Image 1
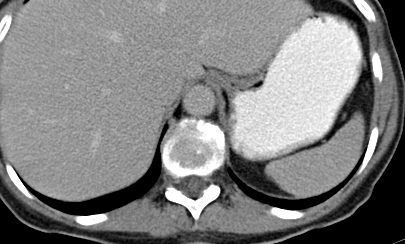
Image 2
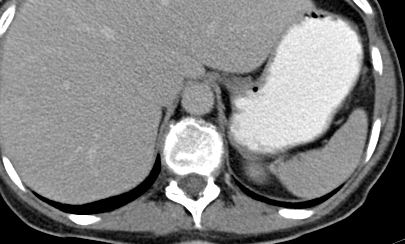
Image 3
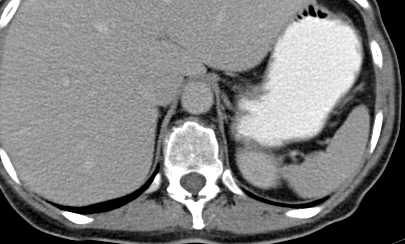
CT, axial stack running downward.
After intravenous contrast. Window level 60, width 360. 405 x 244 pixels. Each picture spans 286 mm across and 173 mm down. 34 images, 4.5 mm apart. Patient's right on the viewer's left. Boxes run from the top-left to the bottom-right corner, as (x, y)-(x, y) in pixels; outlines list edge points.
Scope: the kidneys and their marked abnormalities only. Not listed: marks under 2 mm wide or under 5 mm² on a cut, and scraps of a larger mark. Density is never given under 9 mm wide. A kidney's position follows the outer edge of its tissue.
Left kidney: first seen on image 2. Image 2: left kidney (243, 160)-(268, 185). Images 1 to 3: no focal abnormality recorded.
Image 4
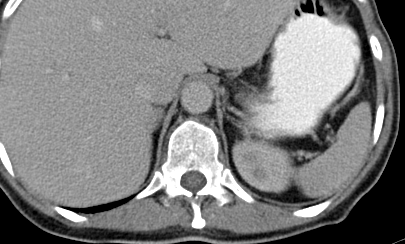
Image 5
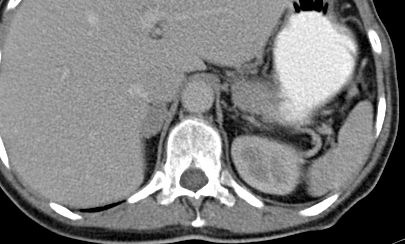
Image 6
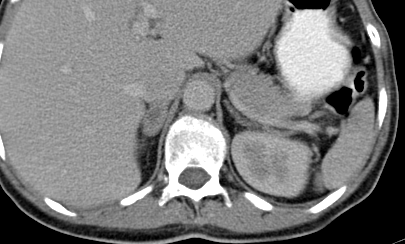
On image 5, left kidney (229, 135)-(302, 196). No focal abnormality is marked on images 4 to 6.
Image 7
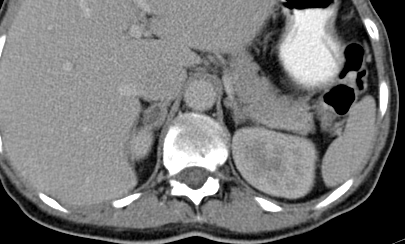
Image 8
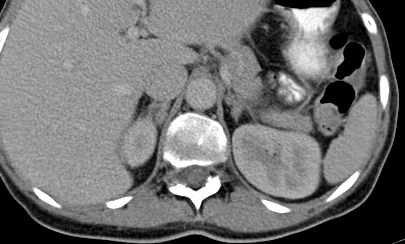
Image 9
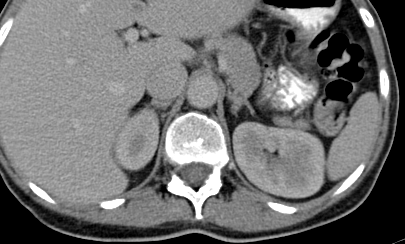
The right kidney comes into view on image 7. Image 8: right kidney (122, 117)-(158, 166) and left kidney (230, 123)-(324, 201). Images 7 to 9: no focal abnormality recorded.
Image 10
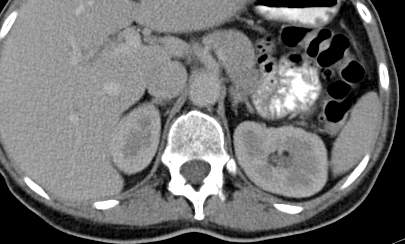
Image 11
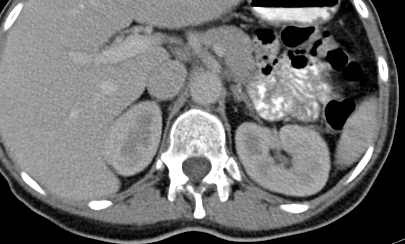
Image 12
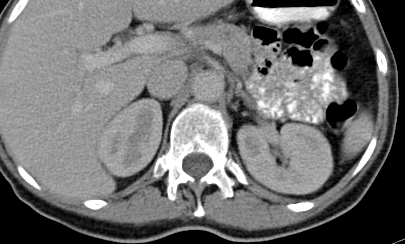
On image 10, right kidney (109, 103)-(163, 175) and left kidney (232, 120)-(329, 200). Images 10 to 12: no focal abnormality recorded.
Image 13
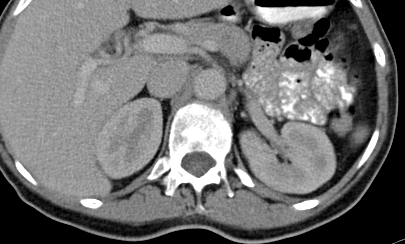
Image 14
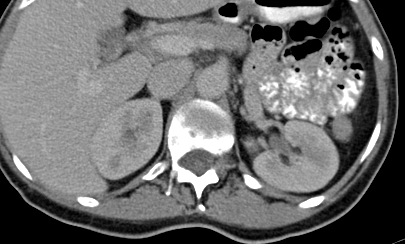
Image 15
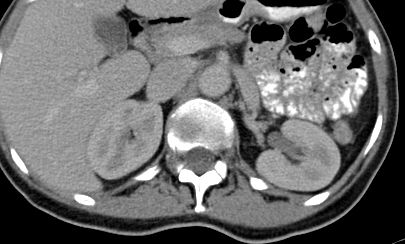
Image 14: right kidney (89, 98)-(165, 182). No focal abnormality is marked on images 13 to 15.
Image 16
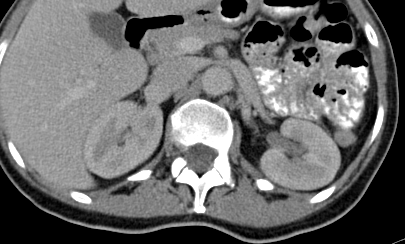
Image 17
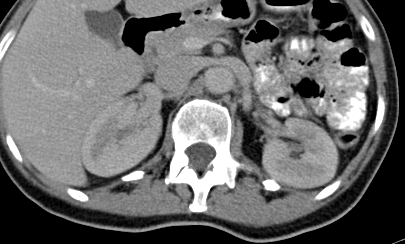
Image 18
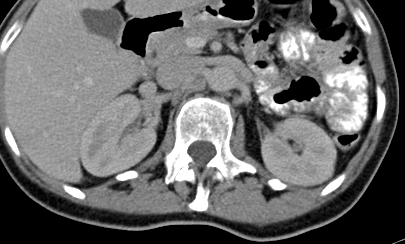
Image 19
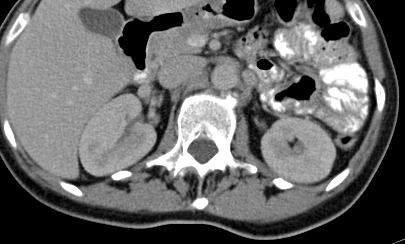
Image 16: right kidney (82, 98)-(165, 181) and left kidney (257, 116)-(343, 191). Images 16 to 19: no focal abnormality recorded.
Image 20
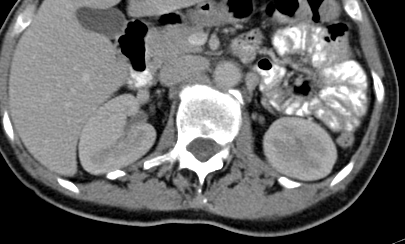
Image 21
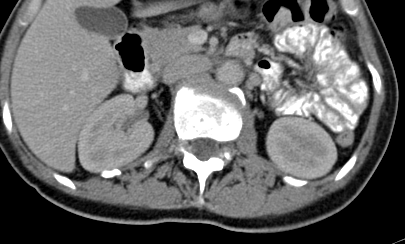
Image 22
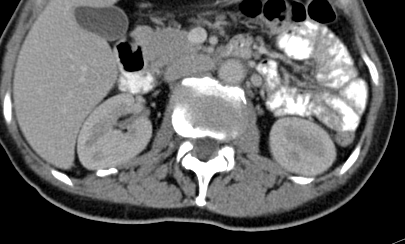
On image 20, right kidney (77, 93)-(158, 177) and left kidney (261, 115)-(339, 183). No focal abnormality is marked on images 20 to 22.
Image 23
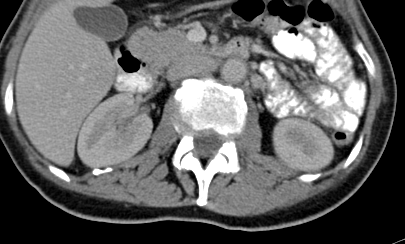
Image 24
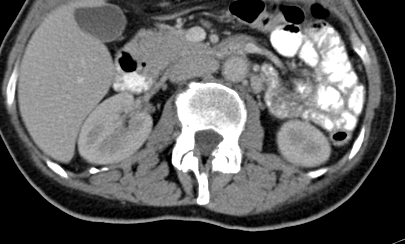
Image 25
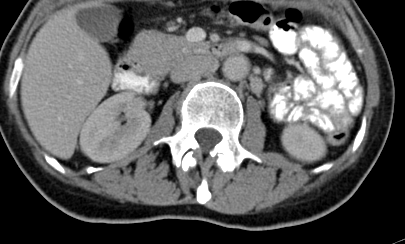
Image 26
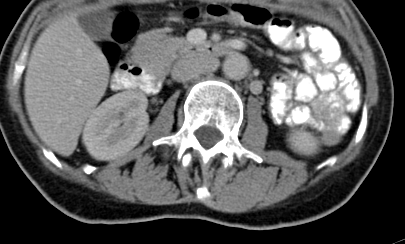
On image 23, right kidney (75, 91)-(154, 169) and left kidney (271, 116)-(336, 173). No focal abnormality is marked on images 23 to 26. Left kidney: last seen on image 26.
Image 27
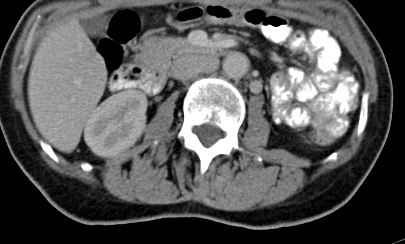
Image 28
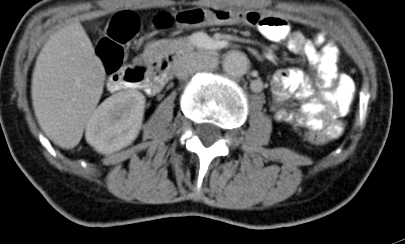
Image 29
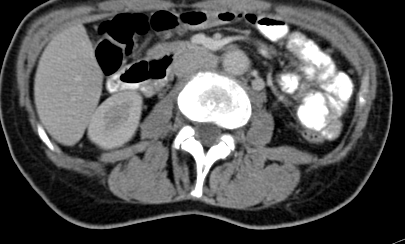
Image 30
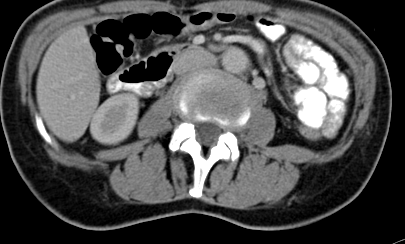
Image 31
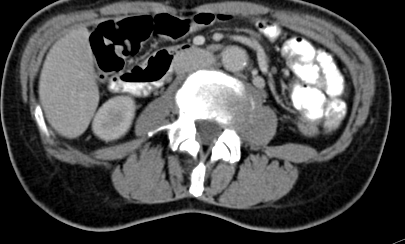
Image 27: right kidney (83, 87)-(150, 161). Images 27 to 31: no focal abnormality recorded.
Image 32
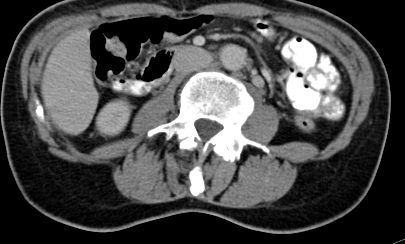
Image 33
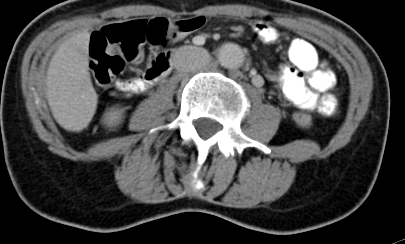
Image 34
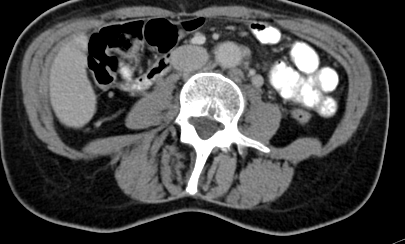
Images 32 to 34: no focal abnormality recorded. The right kidney ends on image 33.
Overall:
The right kidney measures about 12.5 cm from pole to pole (tissue volume about 180 mL), with no marked focal abnormalities.
The left kidney measures about 12 cm from pole to pole (tissue volume about 190 mL), with no marked focal abnormalities.